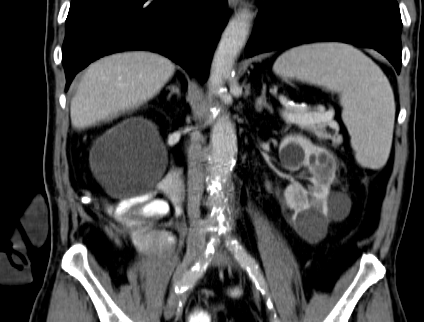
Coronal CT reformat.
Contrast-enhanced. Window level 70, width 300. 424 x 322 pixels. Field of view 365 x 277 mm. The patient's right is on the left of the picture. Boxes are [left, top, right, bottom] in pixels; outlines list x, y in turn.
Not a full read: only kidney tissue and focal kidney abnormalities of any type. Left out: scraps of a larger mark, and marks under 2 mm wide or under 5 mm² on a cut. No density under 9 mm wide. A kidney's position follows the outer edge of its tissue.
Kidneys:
On the right, this cut meets only the lesion; it joins the kidney tissue on other slices. Left kidney tissue: outline [294, 132, 305, 136, 315, 146, 319, 146, 322, 148, 330, 148, 332, 150, 332, 152, 337, 157, 337, 179, 331, 188, 333, 192, 327, 198, 327, 216, 323, 214, 321, 209, 305, 209, 297, 214, 295, 222, 291, 226, 287, 223, 287, 219, 292, 215, 292, 214, 287, 204, 286, 197, 283, 194, 285, 188, 293, 181, 299, 181, 305, 186, 308, 186, 313, 183, 308, 179, 307, 170, 304, 167, 299, 167, 305, 154, 304, 149, 299, 143, 289, 142, 279, 151, 283, 139].
The right kidney has a lesion of 75 by 67 mm, outline [131, 116, 144, 117, 146, 120, 150, 120, 156, 126, 162, 142, 163, 149, 167, 155, 166, 156, 168, 161, 167, 167, 159, 183, 153, 191, 140, 197, 134, 197, 129, 200, 120, 201, 114, 197, 110, 197, 104, 191, 89, 170, 90, 152, 98, 138, 100, 138, 106, 131, 110, 130, 122, 120]; about 15 HU inside, near water density. Lesion of the left kidney, medial part, 20 by 9 mm, at [274, 189, 290, 212]; attenuation near 15 HU, darker than the nearby kidney tissue (about 105 HU). Lesion of the left kidney, medial part, 22 by 21 mm, at [278, 141, 306, 168]; average density 5 HU, close to water in density. Lesion of the left kidney, lateral lower pole, 55 by 37 mm, outline [331, 192, 344, 192, 349, 196, 352, 201, 350, 214, 343, 221, 340, 222, 330, 219, 328, 221, 328, 229, 326, 236, 319, 244, 312, 246, 299, 237, 295, 232, 292, 223, 295, 221, 297, 213, 303, 209, 308, 209, 312, 207, 317, 209, 321, 208, 323, 210, 323, 213, 326, 215, 327, 196]; mean about 20 HU, close to water in density, hypodense to the adjacent parenchyma (85 HU). 30 by 20 mm lesion of the left kidney, outline [321, 152, 324, 152, 335, 164, 331, 170, 331, 176, 329, 179, 330, 184, 327, 185, 321, 184, 316, 179, 318, 175, 314, 169, 313, 165, 310, 163, 310, 155, 311, 154, 317, 158]; attenuation near 40 HU, hypodense to the adjacent parenchyma (80 HU).
Impression: five marked lesions on this image; the largest, on the right, measures 75 by 67 mm.